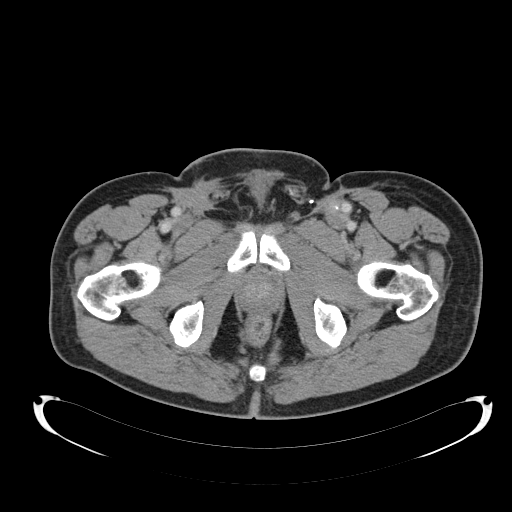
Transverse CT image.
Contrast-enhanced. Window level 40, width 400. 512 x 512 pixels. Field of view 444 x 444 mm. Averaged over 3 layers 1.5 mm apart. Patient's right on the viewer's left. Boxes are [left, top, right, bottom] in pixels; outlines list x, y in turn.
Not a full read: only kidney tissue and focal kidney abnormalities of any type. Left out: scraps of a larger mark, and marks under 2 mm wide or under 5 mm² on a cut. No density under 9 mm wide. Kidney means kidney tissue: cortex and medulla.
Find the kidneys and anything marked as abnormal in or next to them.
No kidney is on this slice, which lies about 20 cm below the level of the kidneys.